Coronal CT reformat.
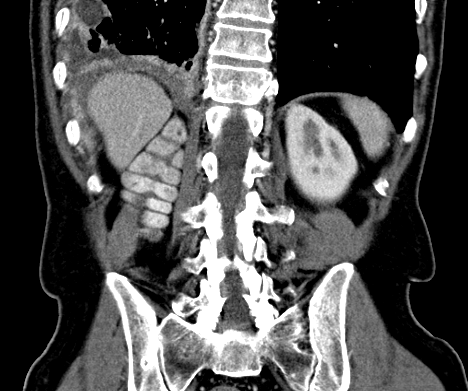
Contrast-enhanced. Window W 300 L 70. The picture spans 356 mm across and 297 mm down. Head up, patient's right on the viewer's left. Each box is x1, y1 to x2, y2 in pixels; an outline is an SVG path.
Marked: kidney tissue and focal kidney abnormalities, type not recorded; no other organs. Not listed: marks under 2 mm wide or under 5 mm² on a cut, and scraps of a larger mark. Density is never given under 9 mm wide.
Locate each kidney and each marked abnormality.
The right kidney is not seen on this cut. Left kidney x1=284 y1=101 x2=360 y2=204.
- Left renal focal lesion, at x1=311 y1=168 x2=319 y2=173; smaller than 5 mm in this plane.